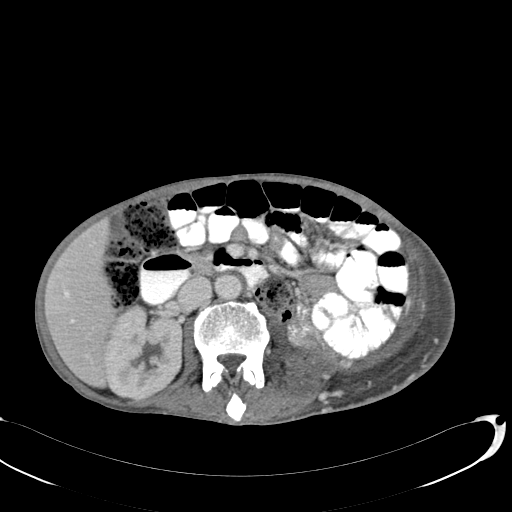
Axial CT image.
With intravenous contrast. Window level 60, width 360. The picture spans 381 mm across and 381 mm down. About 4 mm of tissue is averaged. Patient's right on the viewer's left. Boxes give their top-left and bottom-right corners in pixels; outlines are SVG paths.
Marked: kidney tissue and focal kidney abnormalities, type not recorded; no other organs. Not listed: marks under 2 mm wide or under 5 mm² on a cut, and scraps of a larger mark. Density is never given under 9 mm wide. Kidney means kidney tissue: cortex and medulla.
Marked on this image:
Right kidney tissue: outline M132 308H140L144 311L146 318L144 326L145 327H149L151 322L157 321L158 319H174L181 325L182 328L181 368L168 385L156 393L140 400L121 397L114 392L108 380L105 364V354L114 328L120 316L124 312Z. The left renal fossa holds no kidney.
No focal abnormality is marked in the right kidney on this image.